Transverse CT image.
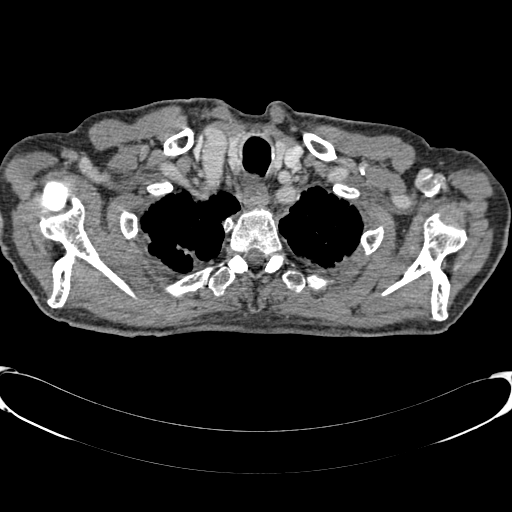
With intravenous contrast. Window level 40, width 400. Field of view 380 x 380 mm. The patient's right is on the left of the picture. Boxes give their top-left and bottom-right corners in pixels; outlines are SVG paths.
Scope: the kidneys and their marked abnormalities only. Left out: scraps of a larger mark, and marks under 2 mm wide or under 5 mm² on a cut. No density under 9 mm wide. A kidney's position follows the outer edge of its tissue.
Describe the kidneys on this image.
This slice is roughly 25 cm above the level of the kidneys and shows no kidney.